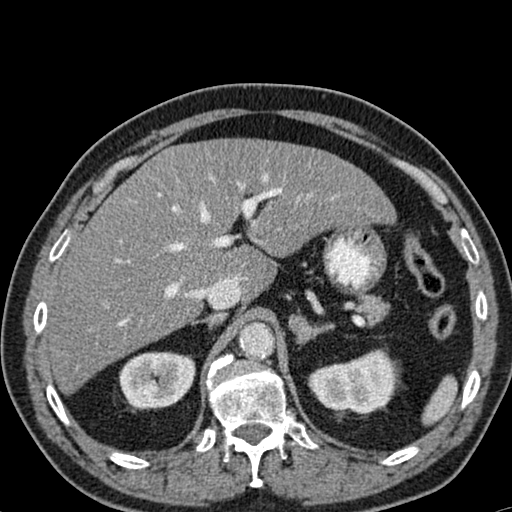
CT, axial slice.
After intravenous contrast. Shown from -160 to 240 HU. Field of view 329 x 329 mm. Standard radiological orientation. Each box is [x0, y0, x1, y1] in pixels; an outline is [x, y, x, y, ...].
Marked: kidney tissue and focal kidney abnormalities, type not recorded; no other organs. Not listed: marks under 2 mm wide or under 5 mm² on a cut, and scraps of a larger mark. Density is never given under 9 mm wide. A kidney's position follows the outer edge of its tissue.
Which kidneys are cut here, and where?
Right kidney tissue: [117, 351, 196, 409]; the slice crosses its upper pole. Left kidney tissue: [308, 351, 398, 415]; the slice crosses its upper pole.
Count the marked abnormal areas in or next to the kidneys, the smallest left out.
None to list on this cut.
The right kidney shows no marked abnormality here.